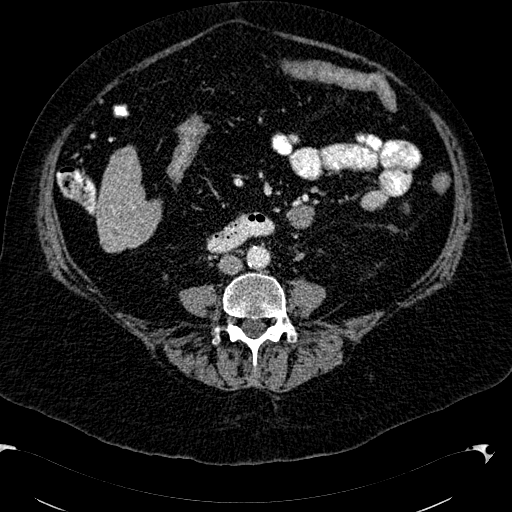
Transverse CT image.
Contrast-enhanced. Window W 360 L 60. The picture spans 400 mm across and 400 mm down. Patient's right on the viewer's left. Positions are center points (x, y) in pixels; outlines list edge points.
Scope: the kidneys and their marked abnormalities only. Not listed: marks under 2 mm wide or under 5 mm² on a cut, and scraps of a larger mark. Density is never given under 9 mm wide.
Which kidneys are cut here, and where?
The slice lies below the level of the kidneys, by less than 3 cm; no kidney tissue is cut.
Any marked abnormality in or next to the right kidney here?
No.
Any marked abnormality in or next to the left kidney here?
No.